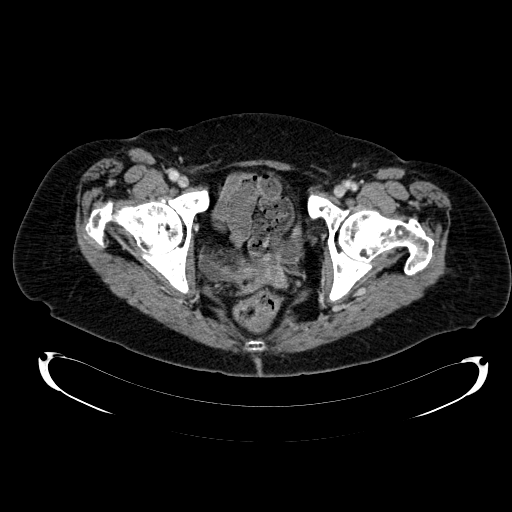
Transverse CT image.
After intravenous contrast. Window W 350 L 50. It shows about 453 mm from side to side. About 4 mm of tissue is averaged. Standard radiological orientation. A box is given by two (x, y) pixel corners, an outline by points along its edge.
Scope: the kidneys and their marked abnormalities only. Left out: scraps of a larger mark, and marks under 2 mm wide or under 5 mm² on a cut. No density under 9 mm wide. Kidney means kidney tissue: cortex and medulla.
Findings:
The slice lies below the level of the kidneys, by roughly 16 cm; no kidney tissue is cut.